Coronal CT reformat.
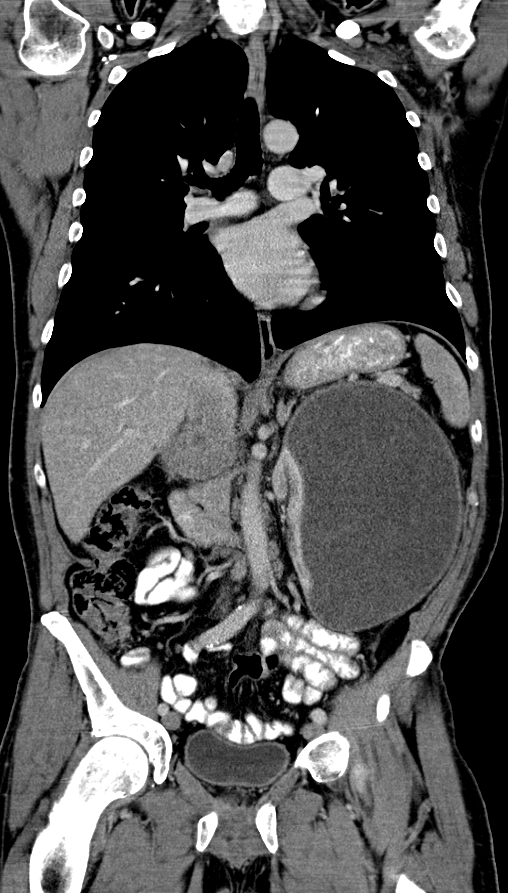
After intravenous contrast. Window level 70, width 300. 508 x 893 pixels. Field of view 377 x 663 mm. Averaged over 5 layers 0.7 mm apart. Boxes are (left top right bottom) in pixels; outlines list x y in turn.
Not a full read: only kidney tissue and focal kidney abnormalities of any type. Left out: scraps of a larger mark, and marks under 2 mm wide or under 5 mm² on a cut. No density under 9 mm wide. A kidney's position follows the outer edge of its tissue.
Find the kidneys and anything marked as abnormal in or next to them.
No right kidney on this image. Left kidney tissue: outline (286 445 289 446 303 474 302 500 300 510 300 527 303 551 301 560 304 566 309 570 309 588 307 596 296 571 289 547 288 525 285 519 285 507 283 503 280 503 277 500 273 484 274 469).
| Finding and side | Description | Size on this cut | Attenuation | Position |
|---|---|---|---|---|
| focal lesion, left kidney | - | 18.6 x 13.8 cm | average density 15 HU, near water density | outline (360 381 375 382 395 389 407 396 428 414 446 439 456 458 459 472 462 492 462 502 459 511 462 519 462 526 455 552 447 568 432 589 416 605 409 610 404 611 371 628 363 629 357 632 344 632 327 627 317 619 307 607 306 599 308 594 307 590 309 586 307 574 309 572 301 562 303 551 300 529 300 507 302 498 303 475 285 438 290 430 293 419 299 408 316 390 323 389 343 382) |